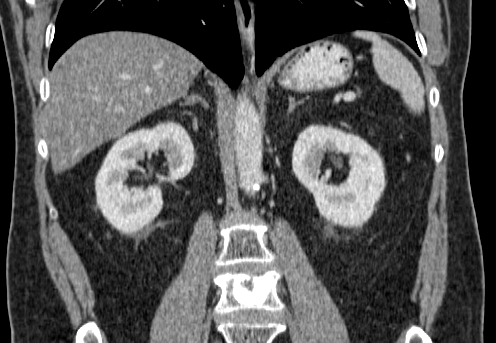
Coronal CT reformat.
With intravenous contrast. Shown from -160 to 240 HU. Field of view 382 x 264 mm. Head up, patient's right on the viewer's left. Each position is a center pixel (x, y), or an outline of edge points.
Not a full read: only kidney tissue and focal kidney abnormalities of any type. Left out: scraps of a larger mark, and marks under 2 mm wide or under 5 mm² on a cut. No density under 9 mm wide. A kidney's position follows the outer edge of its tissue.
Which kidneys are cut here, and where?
Right kidney tissue: outline (166, 121) (174, 121) (176, 123) (180, 123) (188, 133) (191, 141) (195, 146) (194, 166) (191, 172) (186, 177) (182, 179) (171, 179) (170, 171) (164, 153) (162, 151) (158, 154) (154, 154) (152, 152) (146, 152) (143, 155) (143, 158) (138, 163) (140, 168) (135, 172) (129, 173) (128, 181) (126, 181) (124, 184) (129, 187) (149, 187) (156, 184) (162, 192) (163, 205) (157, 218) (150, 224) (131, 234) (123, 234) (116, 230) (104, 218) (96, 197) (95, 179) (104, 161) (105, 156) (117, 140) (125, 134) (132, 131) (138, 131) (140, 129) (151, 129) (160, 123) (164, 123). Left kidney tissue: outline (318, 125) (322, 127) (330, 127) (332, 129) (337, 129) (339, 131) (360, 138) (375, 150) (381, 160) (385, 172) (384, 189) (382, 190) (375, 204) (371, 218) (362, 224) (344, 226) (342, 224) (332, 222) (326, 218) (320, 212) (319, 208) (316, 205) (314, 194) (302, 183) (300, 183) (294, 173) (292, 156) (294, 146) (297, 140) (305, 127) (316, 127).
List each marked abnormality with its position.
The left kidney shows no marked focal abnormality here.